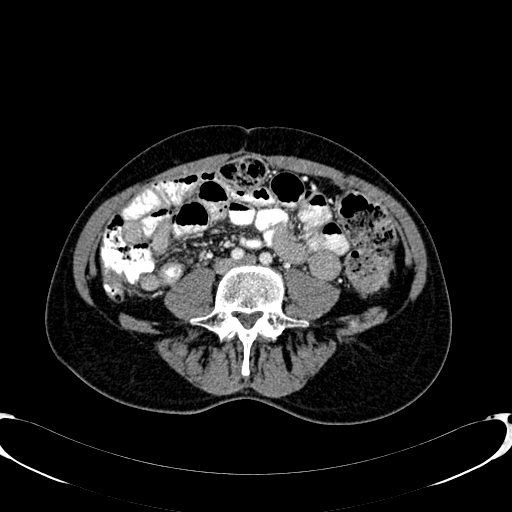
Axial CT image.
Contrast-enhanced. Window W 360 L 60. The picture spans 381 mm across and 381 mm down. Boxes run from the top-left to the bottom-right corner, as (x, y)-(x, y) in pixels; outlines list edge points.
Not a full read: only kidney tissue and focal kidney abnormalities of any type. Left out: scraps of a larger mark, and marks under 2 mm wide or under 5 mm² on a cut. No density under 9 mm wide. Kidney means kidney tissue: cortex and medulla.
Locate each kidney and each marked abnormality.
This slice is roughly 3 cm below the level of the kidneys and shows no kidney.